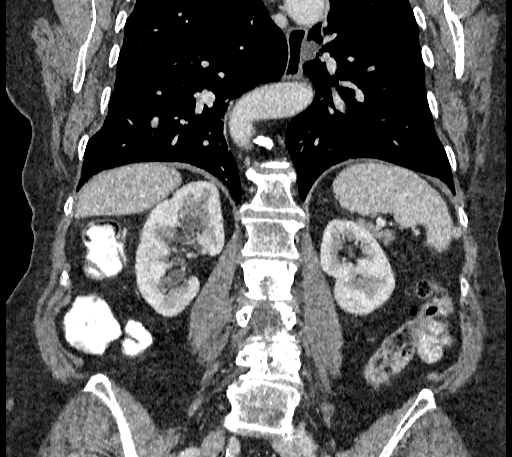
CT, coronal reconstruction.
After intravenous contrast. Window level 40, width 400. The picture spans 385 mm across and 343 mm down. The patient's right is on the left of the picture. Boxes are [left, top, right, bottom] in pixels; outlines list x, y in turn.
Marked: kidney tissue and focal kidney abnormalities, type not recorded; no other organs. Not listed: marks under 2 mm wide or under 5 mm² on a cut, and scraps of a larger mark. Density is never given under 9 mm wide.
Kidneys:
Right kidney tissue: [133, 178, 226, 319]. The left renal parenchyma is at [318, 217, 397, 317].
No focal abnormality is marked in either kidney on this image.